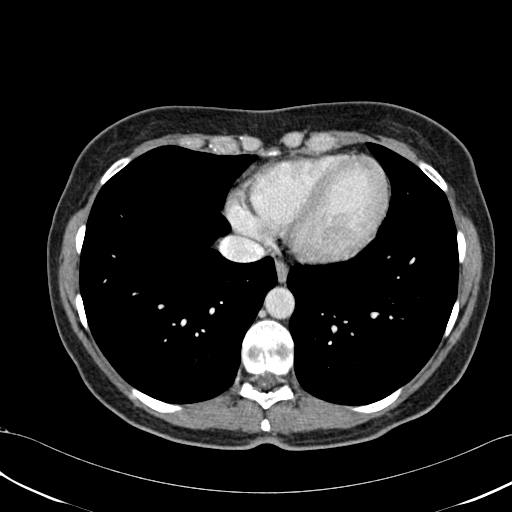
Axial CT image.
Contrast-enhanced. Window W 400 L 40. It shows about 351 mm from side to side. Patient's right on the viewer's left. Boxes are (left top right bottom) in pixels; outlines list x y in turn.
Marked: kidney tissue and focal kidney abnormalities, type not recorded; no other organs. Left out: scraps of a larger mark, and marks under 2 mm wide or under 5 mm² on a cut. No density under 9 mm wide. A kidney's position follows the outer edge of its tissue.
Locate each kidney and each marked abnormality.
This slice is roughly 5 cm above the level of the kidneys and shows no kidney.